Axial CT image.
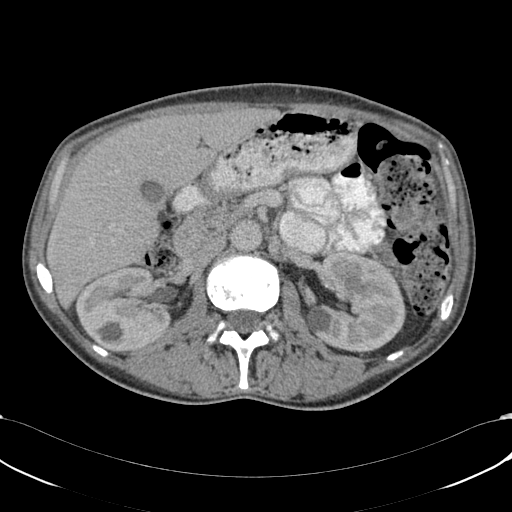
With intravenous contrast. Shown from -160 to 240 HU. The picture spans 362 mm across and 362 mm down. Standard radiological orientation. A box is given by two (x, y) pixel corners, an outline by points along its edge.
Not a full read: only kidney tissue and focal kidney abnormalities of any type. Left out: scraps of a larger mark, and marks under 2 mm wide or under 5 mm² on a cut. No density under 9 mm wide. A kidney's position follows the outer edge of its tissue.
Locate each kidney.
The right renal parenchyma is at (74, 266)-(172, 352); the slice crosses its mid portion. Left kidney tissue: outline (336, 252) (351, 252) (358, 254) (362, 257) (374, 260) (387, 269) (393, 275) (399, 285) (402, 302) (405, 308) (403, 325) (392, 341) (372, 352) (352, 352) (347, 351) (345, 349) (335, 348) (330, 346) (327, 342) (323, 342) (319, 337) (314, 334) (317, 330) (326, 330) (330, 322) (330, 316) (321, 309) (319, 305) (320, 304) (325, 304) (335, 311) (344, 311) (356, 317) (359, 316) (351, 312) (351, 303) (345, 296) (340, 295) (335, 291) (330, 290) (324, 286) (324, 258), cut through its mid portion.
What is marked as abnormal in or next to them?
- 17 x 16 mm focal lesion of the right kidney, posterior part, at (98, 321)-(124, 344); mean about 10 HU, close to water in density.
- 19 x 17 mm focal lesion of the left kidney, medial part, at (306, 305)-(331, 334); average density 10 HU, near water density.